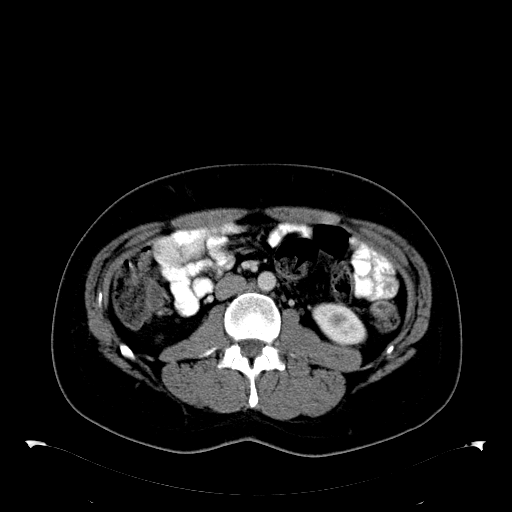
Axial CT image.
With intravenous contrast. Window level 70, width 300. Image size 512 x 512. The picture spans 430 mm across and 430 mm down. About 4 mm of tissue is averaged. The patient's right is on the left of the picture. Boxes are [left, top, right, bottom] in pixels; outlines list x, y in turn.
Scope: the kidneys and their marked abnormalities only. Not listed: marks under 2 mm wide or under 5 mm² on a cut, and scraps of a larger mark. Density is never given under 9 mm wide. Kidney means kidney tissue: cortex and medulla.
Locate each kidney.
This cut lies at the very end of the right kidney. The left renal parenchyma is at [310, 302, 369, 347]; the slice crosses its lower third.
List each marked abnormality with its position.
No focal abnormality is marked in the left kidney on this image.